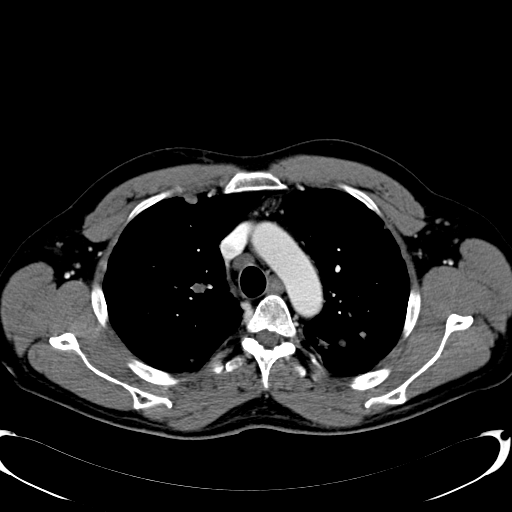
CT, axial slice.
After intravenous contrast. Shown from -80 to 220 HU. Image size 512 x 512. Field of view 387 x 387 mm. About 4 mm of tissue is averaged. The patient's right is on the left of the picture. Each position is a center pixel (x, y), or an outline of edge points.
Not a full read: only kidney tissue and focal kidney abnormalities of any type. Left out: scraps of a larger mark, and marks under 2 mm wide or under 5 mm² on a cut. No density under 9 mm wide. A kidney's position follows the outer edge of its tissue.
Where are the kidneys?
No kidney is on this slice, which lies about 18 cm above the level of the kidney.
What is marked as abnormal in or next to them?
None.